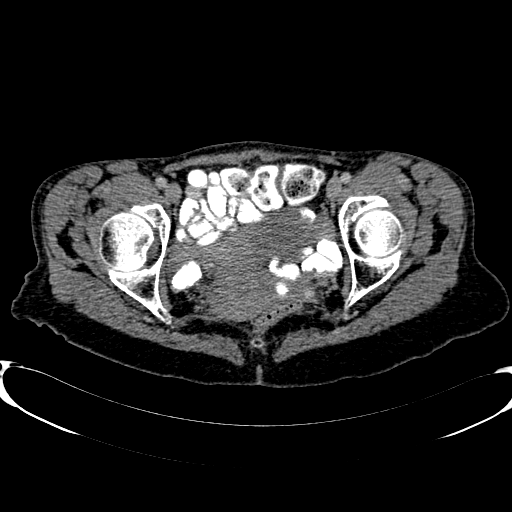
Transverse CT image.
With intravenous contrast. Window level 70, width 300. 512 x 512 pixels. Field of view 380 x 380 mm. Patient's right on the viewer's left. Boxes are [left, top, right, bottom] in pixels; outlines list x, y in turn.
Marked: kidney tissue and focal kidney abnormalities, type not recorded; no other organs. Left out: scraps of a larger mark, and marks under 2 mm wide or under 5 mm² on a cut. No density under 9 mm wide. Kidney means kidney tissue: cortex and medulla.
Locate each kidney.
This slice is about 14 cm below the level of the kidneys and shows no kidney.
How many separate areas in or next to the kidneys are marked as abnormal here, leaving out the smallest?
None.